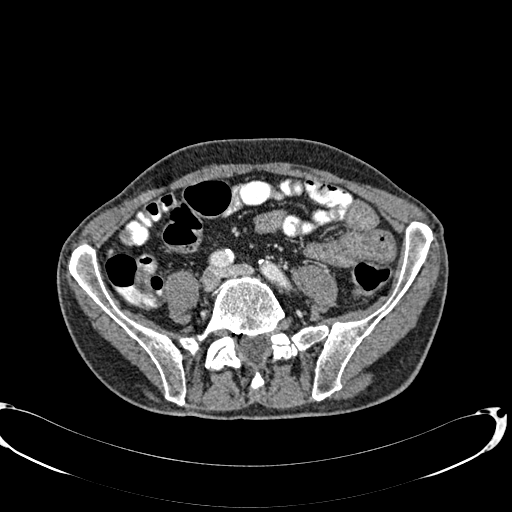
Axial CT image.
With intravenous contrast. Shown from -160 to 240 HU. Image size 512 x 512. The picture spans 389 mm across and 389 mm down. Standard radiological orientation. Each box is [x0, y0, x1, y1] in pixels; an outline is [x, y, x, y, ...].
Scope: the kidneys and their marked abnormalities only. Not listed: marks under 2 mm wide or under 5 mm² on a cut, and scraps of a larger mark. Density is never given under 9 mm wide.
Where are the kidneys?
The slice lies below the level of the kidney, by about 5 cm; no kidney tissue is cut.
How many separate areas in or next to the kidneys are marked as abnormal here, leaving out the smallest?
None.